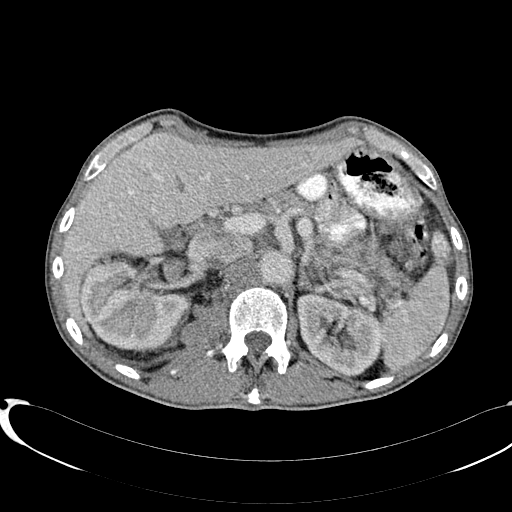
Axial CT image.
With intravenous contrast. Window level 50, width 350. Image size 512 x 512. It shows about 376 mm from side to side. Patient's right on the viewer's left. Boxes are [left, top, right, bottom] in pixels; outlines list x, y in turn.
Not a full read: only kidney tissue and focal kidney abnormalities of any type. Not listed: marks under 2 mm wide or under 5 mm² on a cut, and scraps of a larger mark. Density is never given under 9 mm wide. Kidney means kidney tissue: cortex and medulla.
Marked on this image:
Right kidney tissue: [79, 257, 192, 353]. Left kidney [296, 293, 383, 378]; the slice crosses its upper pole.
Focal abnormality of the right kidney, at [88, 299, 94, 305]; only its edge is cut here.
No focal abnormality is marked in the left kidney on this image.